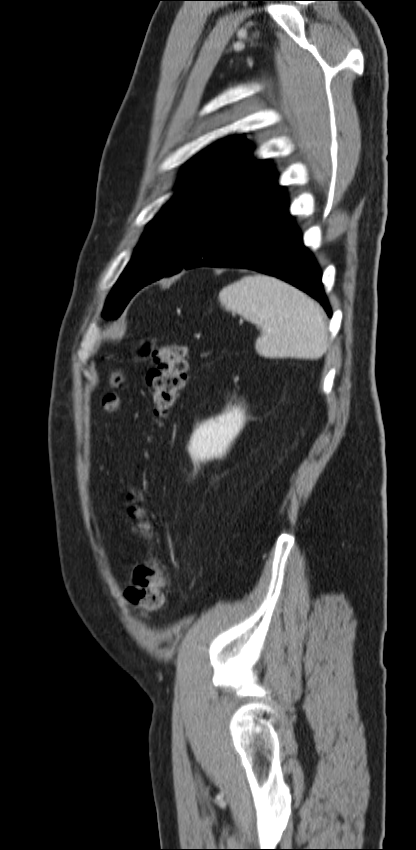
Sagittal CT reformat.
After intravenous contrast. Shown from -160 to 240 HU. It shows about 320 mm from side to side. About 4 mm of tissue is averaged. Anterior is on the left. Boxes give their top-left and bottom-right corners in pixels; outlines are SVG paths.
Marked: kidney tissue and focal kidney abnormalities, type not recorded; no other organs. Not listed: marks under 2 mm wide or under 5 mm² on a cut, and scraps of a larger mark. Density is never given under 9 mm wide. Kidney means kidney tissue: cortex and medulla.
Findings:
Left kidney x1=188 y1=404 x2=246 y2=462.
No focal lesion is recorded in the left kidney on this cut.